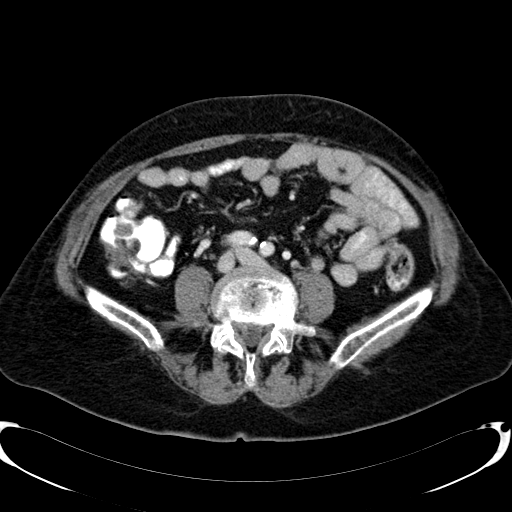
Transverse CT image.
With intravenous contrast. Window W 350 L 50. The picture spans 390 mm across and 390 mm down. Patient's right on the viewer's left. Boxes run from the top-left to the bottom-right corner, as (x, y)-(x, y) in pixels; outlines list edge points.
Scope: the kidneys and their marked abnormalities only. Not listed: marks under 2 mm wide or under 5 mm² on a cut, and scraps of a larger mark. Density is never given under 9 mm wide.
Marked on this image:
This slice is about 3 cm below the level of the kidney and shows no kidney.